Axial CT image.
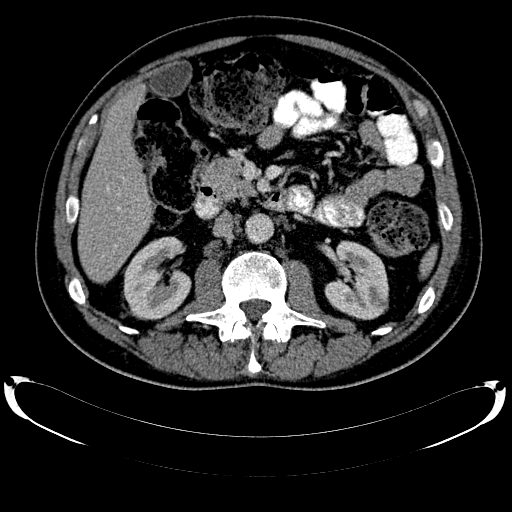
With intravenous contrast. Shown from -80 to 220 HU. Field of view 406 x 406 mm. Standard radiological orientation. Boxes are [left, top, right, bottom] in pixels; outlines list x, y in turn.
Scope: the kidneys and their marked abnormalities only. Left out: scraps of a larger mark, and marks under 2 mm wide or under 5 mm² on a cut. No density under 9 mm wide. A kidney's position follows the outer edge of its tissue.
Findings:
Right kidney tissue: [122, 235, 194, 322], cut through its middle third. Left kidney [322, 239, 391, 321]; the slice crosses its middle third.
No focal lesion is recorded in the left kidney on this cut.